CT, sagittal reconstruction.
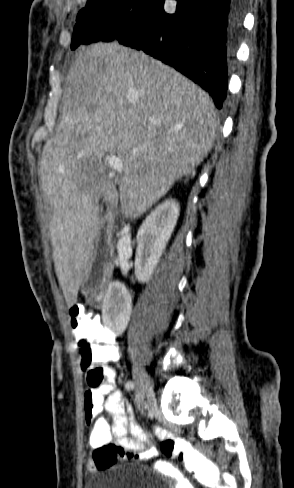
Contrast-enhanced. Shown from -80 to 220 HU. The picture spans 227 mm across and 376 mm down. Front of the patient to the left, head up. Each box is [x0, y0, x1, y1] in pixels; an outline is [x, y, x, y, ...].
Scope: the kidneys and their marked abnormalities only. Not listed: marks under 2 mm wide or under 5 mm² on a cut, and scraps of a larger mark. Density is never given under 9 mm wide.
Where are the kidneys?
Right kidney tissue: in two parts, outline [114, 282, 124, 284, 125, 289, 130, 294, 129, 296, 131, 298, 130, 302, 131, 311, 129, 314, 129, 320, 123, 328, 122, 332, 111, 332, 108, 327, 104, 326, 105, 324, 102, 320, 107, 286, 108, 284, 112, 284] and outline [169, 197, 173, 198, 179, 208, 177, 225, 170, 233, 167, 246, 159, 260, 158, 266, 154, 266, 152, 268, 153, 272, 148, 278, 146, 278, 145, 280, 139, 280, 137, 278, 135, 265, 137, 260, 136, 251, 139, 246, 137, 241, 138, 233, 152, 210].
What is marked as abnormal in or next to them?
No focal lesion is recorded in the right kidney on this cut.